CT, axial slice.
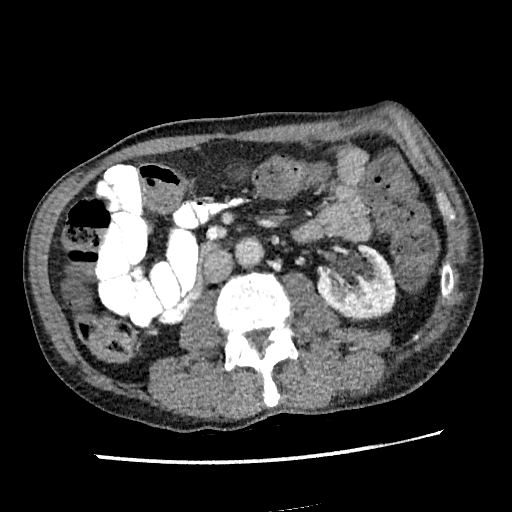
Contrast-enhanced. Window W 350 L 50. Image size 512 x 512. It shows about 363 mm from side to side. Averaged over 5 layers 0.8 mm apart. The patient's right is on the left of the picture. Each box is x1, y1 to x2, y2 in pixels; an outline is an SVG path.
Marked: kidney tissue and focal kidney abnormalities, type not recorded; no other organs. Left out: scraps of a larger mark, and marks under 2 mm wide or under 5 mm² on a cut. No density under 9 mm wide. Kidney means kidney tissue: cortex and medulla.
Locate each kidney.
The right kidney is not seen on this cut. Left kidney x1=316 y1=244 x2=397 y2=321, at the level of its mid portion.
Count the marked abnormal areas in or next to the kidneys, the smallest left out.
None.
No focal abnormality is recorded in the left kidney on this cut.